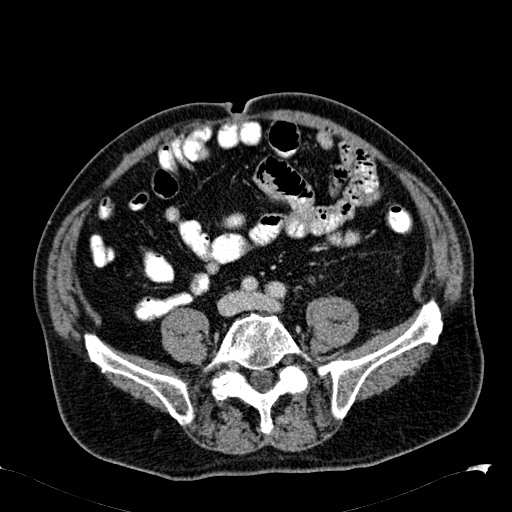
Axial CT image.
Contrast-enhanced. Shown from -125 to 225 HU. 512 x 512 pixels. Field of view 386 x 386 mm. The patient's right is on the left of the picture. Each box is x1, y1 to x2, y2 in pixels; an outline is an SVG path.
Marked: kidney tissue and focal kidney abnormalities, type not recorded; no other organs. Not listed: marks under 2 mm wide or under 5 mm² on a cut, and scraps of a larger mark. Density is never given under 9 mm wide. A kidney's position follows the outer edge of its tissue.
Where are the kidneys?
The slice lies below the level of the kidney, by less than 3 cm; no kidney tissue is cut.
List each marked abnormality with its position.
None.